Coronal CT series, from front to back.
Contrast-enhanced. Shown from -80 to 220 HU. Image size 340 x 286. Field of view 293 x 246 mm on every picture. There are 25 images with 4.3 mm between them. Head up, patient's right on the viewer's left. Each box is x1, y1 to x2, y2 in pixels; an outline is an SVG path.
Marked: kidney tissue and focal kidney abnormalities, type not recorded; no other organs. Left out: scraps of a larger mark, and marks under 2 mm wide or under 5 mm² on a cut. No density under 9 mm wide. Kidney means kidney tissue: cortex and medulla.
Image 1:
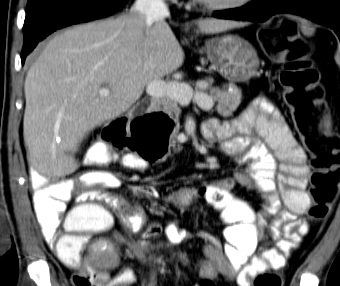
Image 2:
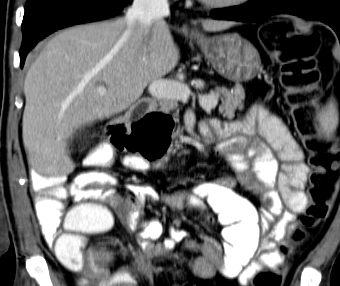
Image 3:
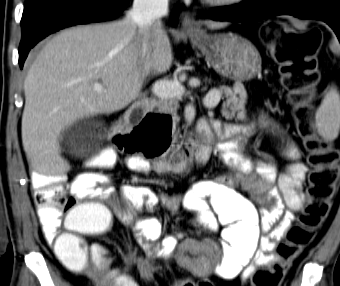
A focal abnormality on the right continues beyond image 3.
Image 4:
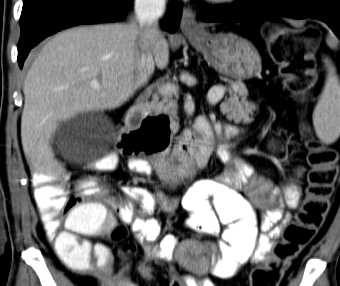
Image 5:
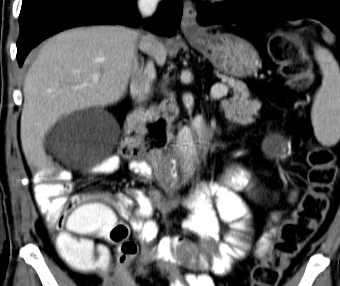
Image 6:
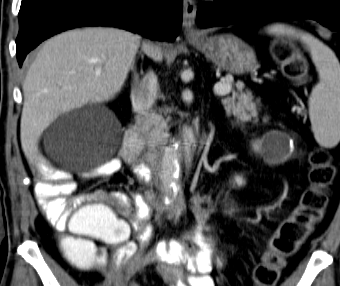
Left kidney: first seen on image 6. The right kidney shows a focal abnormality that goes on past image 6. The left kidney shows a focal abnormality that goes on past image 6.
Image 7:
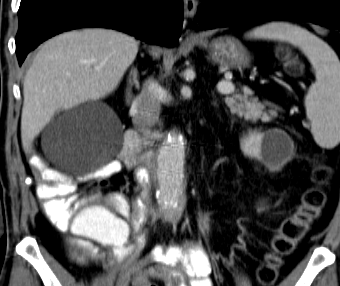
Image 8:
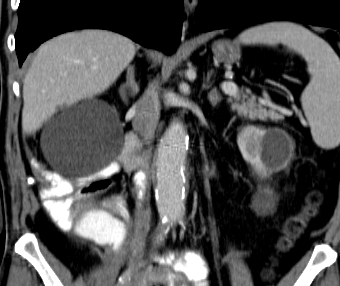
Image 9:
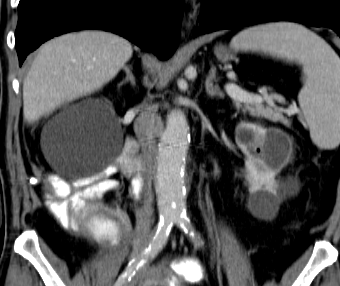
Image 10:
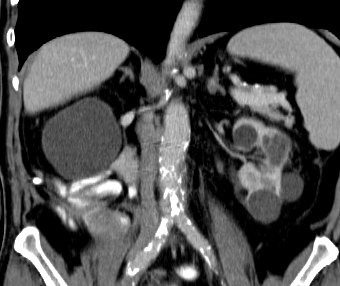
Image 7: left kidney outline M250 129L267 130L263 136L261 142V148L259 151V155L262 159L264 167L257 165L255 161L249 157L240 146L239 138L241 134Z. Left renal focal abnormality, anterior lower pole, on images 8 to 9, widest on image 8 at x1=260 y1=184 x2=267 y2=189. The right kidney shows a focal abnormality that goes on past image 10. Another focal abnormality on the left continues beyond image 10.
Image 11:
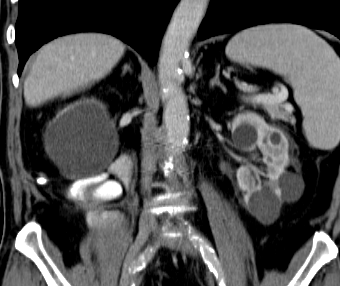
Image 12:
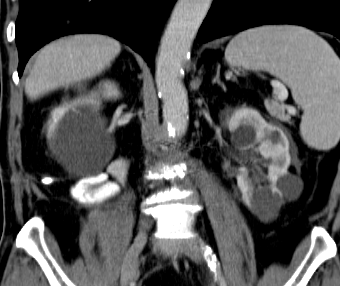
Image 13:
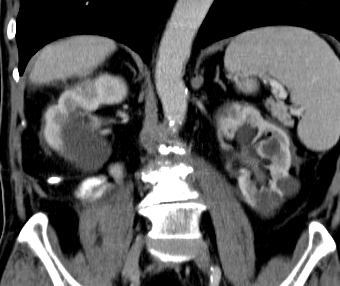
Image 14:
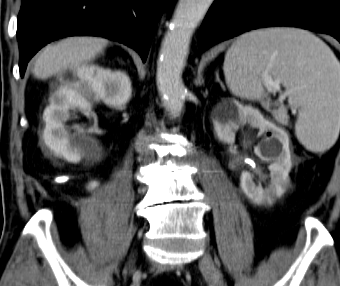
The right kidney comes into view on image 12. On image 11, left kidney outline M244 110H251L263 117L266 122L272 127L287 130V133L290 137L291 158L290 162L286 167V172L280 176L277 182L278 187L281 190V196L279 197L274 190L269 188H263L250 196L248 203L246 205L247 209L239 202V199L243 197V194L238 184L236 174L237 170L241 165H246L250 163L254 164L253 169L255 171H263L265 169L264 166L268 164L266 162H263L261 160L260 150L252 146L257 138V130L253 124L248 122H241L232 132L234 115L237 112Z. Focal abnormality of the left kidney, medial lower pole, 21 x 10 mm, seen from image 10 to 13; on image 11 it is at x1=226 y1=168 x2=242 y2=193; average density 0 HU, darker than the nearby kidney tissue (about 100 HU). 23 x 21 mm focal abnormality of the left kidney, anterior interpolar region, seen from image 9 to 13; on image 11 it is at x1=230 y1=121 x2=258 y2=149; average density 5 HU, near water density. The right kidney has a focal abnormality of 6 x 3 mm, seen on image 13, x1=92 y1=69 x2=99 y2=77. The left kidney has a focal abnormality of 55 x 32 mm, anterolateral lower pole, seen from image 7 to 14; on image 11 it is at outline M285 172H294L302 176L305 183L303 195L297 202L291 204L284 200L282 202L279 218L270 226H263L248 212L246 207L248 199L251 193L262 188H270L275 190L277 194L280 196L281 191L278 188L277 181L279 176Z; mean about 15 HU, near water density, hypodense to the adjacent parenchyma (75 HU). The right kidney has a focal abnormality of 76 x 70 mm, seen from image 2 to 14; on image 9 it is at outline M87 98H95L101 101H105L113 107L114 113L117 117L123 133V146L117 157L105 172L92 178L82 179L76 183H69L66 179L54 173V170L48 164L41 151V131L45 122L52 118L54 115H56L60 110L66 106L77 103Z; about 15 HU inside, close to water in density. A further focal abnormality on the right goes on past image 14. A further focal abnormality on the left goes on past image 14.
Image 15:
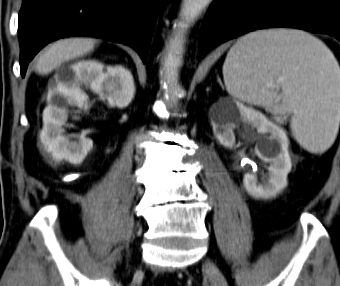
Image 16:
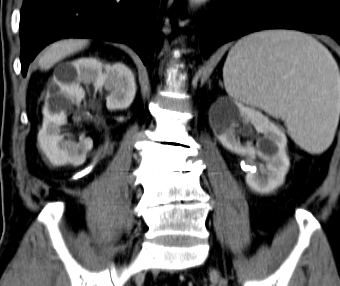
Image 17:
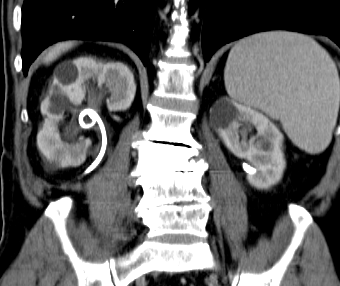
On image 15, right kidney outline M93 58L102 61L106 65L124 66L133 77L135 82L136 89L134 97L132 101L126 106L114 107L109 104L106 98L101 99L96 96L92 92L90 84H83V94L86 101L84 104L72 109L64 128V130L67 133L72 134H75L82 130L92 131L88 133L86 136L91 139L93 147L87 157L79 165L56 164L51 159L48 158V155L46 153L47 146L42 141L40 130L42 125L43 111L46 105L47 87L52 89L50 103L57 108L66 107L69 104L60 92H56L54 90L58 85V84L51 80V77L56 74L58 79L62 83L71 84L76 80L77 77L76 74L71 68L72 64Z and left kidney outline M235 99L252 108L259 110L265 117L278 127L281 129H286L290 135V154L293 161L290 171L289 182L285 191L283 193L277 194L276 195L278 197L272 201L259 202L250 197L244 190L243 178L245 174L254 173L255 180L258 183H266L269 180L268 163L262 162L260 160L255 147L258 146V149L263 157L275 158L280 153V144L273 139L264 138L257 134L256 130L251 125L248 124L241 125L234 131L237 136V141L234 148L227 149L214 140L211 122L215 124L216 130L219 133H223L225 129L228 127L227 124H231L236 120L242 119Z. Left renal focal abnormality, lateral lower pole, seen on image 15, point (279, 194); drawn on only a few slices. Right renal focal abnormality, on image 16 at x1=77 y1=148 x2=83 y2=155; smaller than 5 mm in this plane. 6 x 5 mm focal abnormality of the right kidney, seen from image 15 to 16; on image 15 it is at x1=101 y1=66 x2=109 y2=74. The left kidney has a focal abnormality of 40 x 32 mm, anterolateral part, at the junction of the lower pole and interpolar region, on images 4 to 17, widest on image 8 at x1=258 y1=126 x2=296 y2=173; about 20 HU inside, near water density, darker than the nearby kidney tissue (about 80 HU). The right kidney has a focal abnormality of 5 x 5 mm, on image 17 at x1=42 y1=112 x2=50 y2=119. A further focal abnormality on the right goes on past image 17. Another focal abnormality on the left continues beyond image 17.
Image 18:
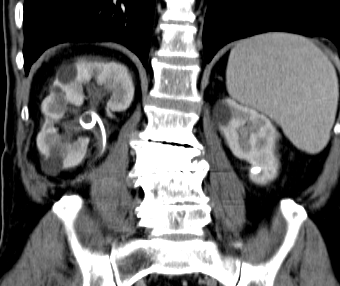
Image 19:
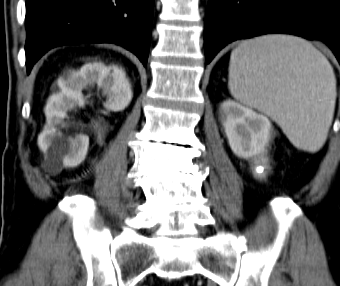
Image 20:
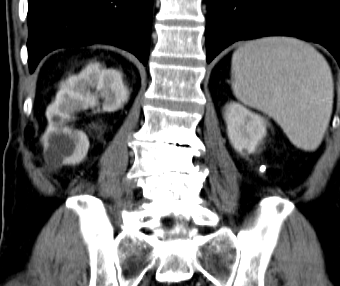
On image 19, left kidney x1=214 y1=97 x2=274 y2=183. 35 x 29 mm focal abnormality of the left kidney, medial upper pole, on images 13 to 19, widest on image 16 at x1=208 y1=95 x2=243 y2=136; mean about 5 HU, near water density, lower than the kidney tissue beside it (about 70 HU). Focal abnormality of the right kidney, 30 x 22 mm, on images 13 to 19, widest on image 16 at outline M49 80H53L55 83L58 84L60 86L62 92L67 93V96L70 98V100L73 103L71 108H69L58 114H51V111L47 101L49 97V89L46 86V82Z; about 15 HU inside, lower than the kidney tissue beside it (about 110 HU). Focal abnormality of the right kidney, 6 x 3 mm, on image 19 at x1=108 y1=69 x2=115 y2=77. 6 x 4 mm focal abnormality of the left kidney, posteromedial interpolar region, on image 20 at x1=241 y1=147 x2=250 y2=154. Right renal focal abnormality, on images 19 to 20, widest on image 19 at x1=61 y1=95 x2=70 y2=100. A further focal abnormality on the right goes on past image 20.
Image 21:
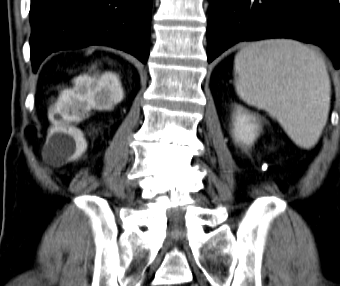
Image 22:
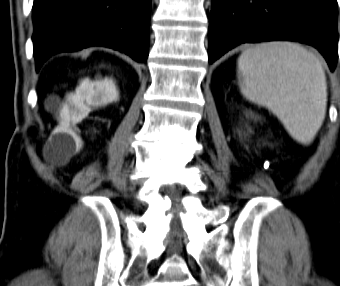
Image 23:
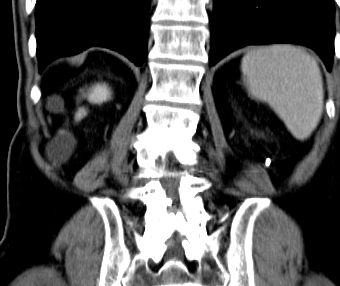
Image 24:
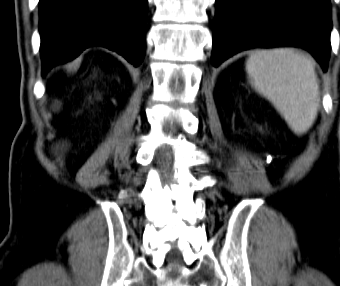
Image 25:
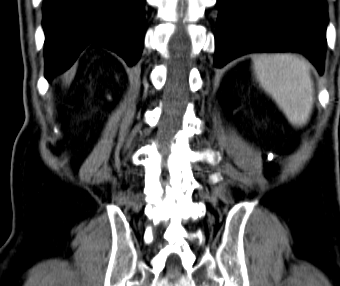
Right renal focal abnormality, on images 22 to 23, widest on image 22 at x1=94 y1=74 x2=104 y2=79. Focal abnormality of the right kidney, on image 23 at x1=88 y1=79 x2=96 y2=84. 20 x 16 mm focal abnormality of the right kidney, seen from image 20 to 24; on image 22 it is at x1=43 y1=92 x2=64 y2=116; about 5 HU inside, near water density, lower than the kidney tissue beside it (about 105 HU). The right kidney has a focal abnormality of 35 x 27 mm, on images 12 to 24, widest on image 21 at x1=41 y1=131 x2=78 y2=168; mean about 5 HU, close to water in density. Left kidney: last seen on image 21. The right kidney ends on image 23.
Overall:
The right kidney has about 130 mL of tissue and twelve marked focal abnormalities seen on these images.
Left kidney: about 10 cm long, about 110 mL of kidney tissue, eight marked focal abnormalities.